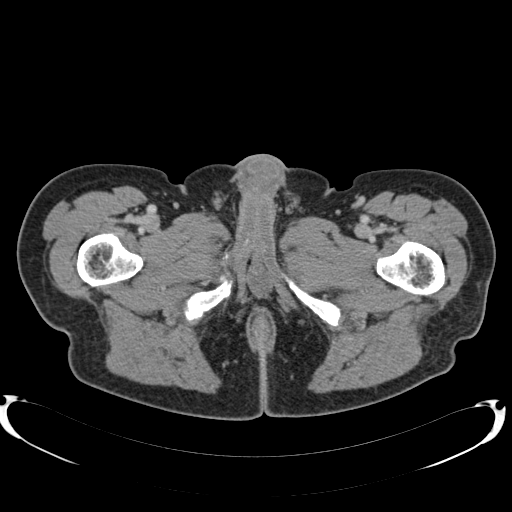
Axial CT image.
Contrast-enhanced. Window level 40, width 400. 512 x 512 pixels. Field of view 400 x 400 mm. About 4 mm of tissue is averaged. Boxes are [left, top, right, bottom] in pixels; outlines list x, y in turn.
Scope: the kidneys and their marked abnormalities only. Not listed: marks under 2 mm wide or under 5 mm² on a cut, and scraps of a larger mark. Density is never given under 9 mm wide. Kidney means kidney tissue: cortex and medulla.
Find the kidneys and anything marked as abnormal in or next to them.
The slice lies below the level of the kidneys, by roughly 23 cm; no kidney tissue is cut.